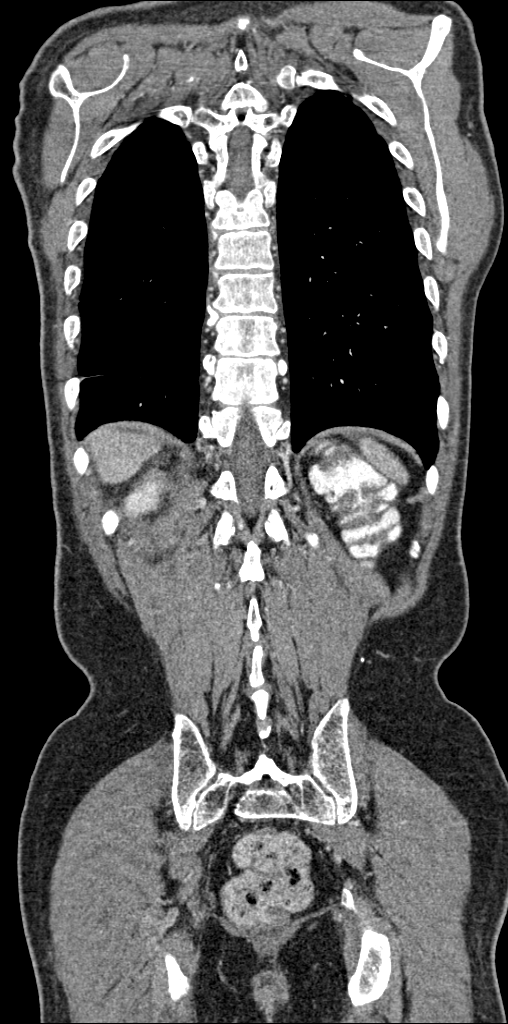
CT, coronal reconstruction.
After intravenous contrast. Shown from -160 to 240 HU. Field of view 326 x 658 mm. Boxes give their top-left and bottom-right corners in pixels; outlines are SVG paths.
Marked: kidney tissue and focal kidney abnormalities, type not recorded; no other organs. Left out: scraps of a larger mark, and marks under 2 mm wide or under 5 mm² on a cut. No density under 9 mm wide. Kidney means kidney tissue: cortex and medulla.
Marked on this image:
The right renal parenchyma is at x1=123 y1=475 x2=163 y2=514. No left kidney on this image.
No focal abnormality is marked in the right kidney on this image.